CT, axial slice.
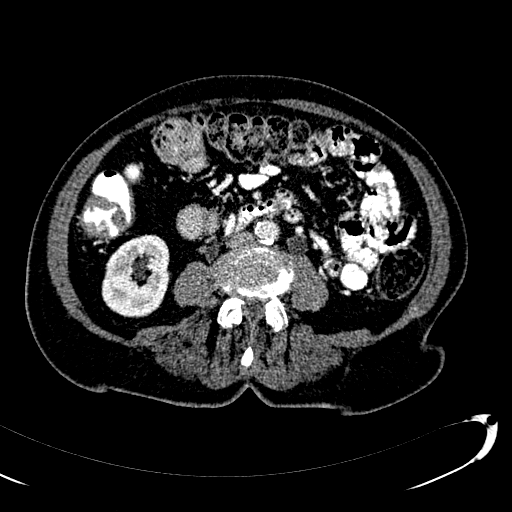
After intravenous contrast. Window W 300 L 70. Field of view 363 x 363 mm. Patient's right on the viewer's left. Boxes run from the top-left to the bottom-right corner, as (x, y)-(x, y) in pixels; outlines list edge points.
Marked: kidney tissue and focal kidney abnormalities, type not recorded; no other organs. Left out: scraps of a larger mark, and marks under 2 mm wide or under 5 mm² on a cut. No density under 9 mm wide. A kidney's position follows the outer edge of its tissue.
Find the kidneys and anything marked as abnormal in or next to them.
Right kidney tissue: (100, 233)-(171, 319). No left kidney on this image.
No focal abnormality is marked in the right kidney on this image.